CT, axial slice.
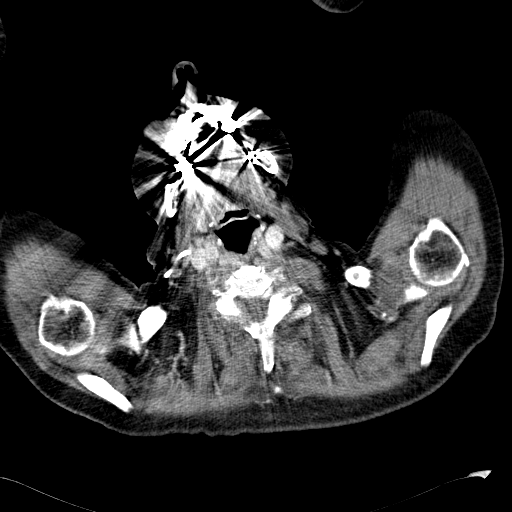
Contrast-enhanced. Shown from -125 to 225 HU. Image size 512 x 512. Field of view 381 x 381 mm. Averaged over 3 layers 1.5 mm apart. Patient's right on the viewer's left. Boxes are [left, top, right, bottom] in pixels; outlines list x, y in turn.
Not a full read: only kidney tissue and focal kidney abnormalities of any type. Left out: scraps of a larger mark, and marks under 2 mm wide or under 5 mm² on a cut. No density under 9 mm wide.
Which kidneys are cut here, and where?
The slice lies above the level of the kidneys, by roughly 23 cm; no kidney tissue is cut.
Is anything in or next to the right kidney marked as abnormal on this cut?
No.
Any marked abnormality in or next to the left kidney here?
No.